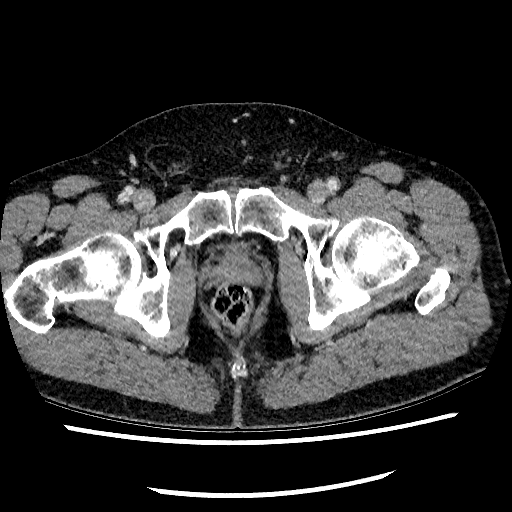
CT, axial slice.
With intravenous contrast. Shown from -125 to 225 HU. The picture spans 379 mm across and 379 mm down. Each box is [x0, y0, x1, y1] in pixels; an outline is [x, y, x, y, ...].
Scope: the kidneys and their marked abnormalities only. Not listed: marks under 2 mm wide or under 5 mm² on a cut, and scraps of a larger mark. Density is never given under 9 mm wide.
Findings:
This slice is about 20 cm below the level of the kidneys and shows no kidney.